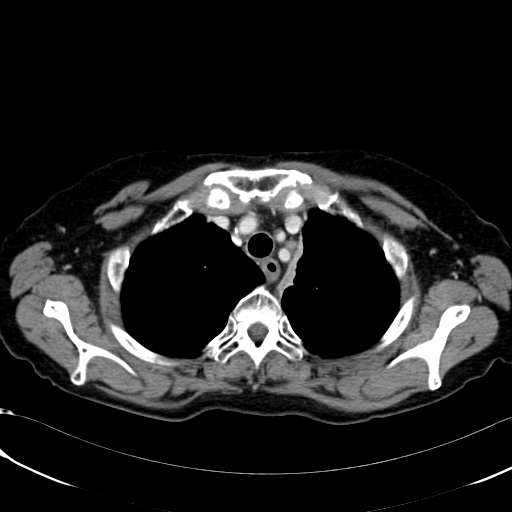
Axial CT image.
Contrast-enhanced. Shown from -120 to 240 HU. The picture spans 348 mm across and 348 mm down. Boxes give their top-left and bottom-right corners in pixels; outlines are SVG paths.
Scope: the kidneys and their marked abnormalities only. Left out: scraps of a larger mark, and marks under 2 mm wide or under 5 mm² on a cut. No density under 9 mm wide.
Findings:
The slice lies above the level of the kidneys, by about 23 cm; no kidney tissue is cut.